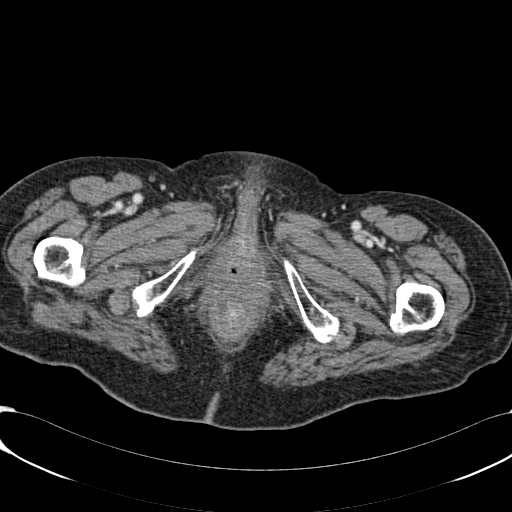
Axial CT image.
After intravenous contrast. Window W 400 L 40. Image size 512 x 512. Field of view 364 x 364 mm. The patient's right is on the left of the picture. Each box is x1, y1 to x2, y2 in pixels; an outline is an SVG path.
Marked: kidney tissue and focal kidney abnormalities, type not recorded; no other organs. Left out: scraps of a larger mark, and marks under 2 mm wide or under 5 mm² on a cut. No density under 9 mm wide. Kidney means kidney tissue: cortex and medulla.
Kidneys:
The slice lies below the level of the kidneys, by roughly 21 cm; no kidney tissue is cut.